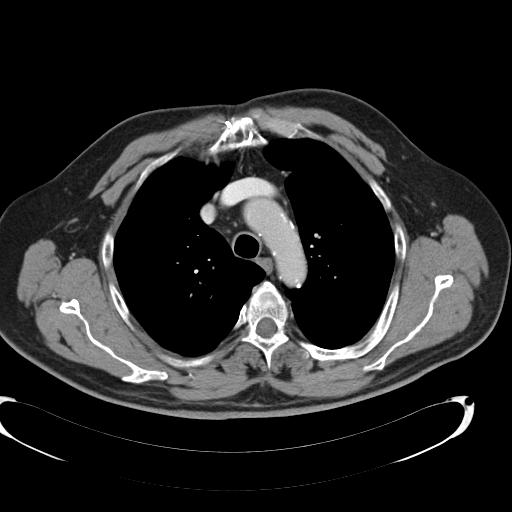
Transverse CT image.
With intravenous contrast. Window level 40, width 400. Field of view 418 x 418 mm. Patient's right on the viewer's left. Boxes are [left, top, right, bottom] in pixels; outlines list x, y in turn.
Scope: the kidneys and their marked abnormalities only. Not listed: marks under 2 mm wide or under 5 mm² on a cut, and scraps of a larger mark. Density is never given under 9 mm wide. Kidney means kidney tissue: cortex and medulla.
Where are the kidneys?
The slice lies above the level of the kidneys, by roughly 21 cm; no kidney tissue is cut.
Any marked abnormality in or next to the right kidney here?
No.
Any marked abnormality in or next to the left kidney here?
No.